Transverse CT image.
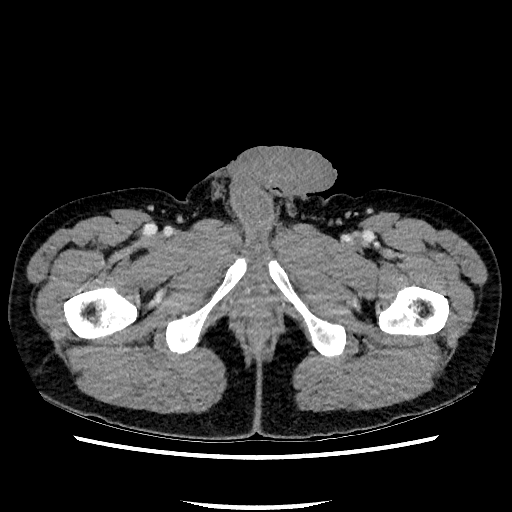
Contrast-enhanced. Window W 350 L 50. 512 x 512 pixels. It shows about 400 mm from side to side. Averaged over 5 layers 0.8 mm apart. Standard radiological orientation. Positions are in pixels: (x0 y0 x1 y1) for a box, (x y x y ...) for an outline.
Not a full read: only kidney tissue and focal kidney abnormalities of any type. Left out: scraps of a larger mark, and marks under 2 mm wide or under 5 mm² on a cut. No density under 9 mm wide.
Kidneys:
The slice lies below the level of the kidneys, by about 25 cm; no kidney tissue is cut.